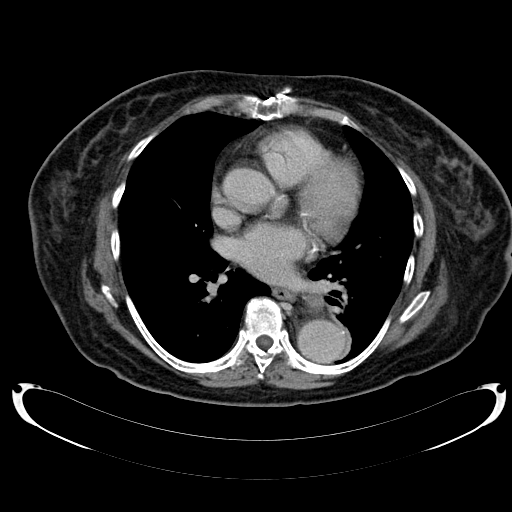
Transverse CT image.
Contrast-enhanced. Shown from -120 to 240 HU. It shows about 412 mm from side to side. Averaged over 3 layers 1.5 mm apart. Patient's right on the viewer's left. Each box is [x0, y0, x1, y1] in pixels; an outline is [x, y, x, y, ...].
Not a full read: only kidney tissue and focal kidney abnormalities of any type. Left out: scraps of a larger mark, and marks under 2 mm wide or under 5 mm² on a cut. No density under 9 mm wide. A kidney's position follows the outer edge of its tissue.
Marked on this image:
No kidney is on this slice, which lies about 12 cm above the level of the kidneys.